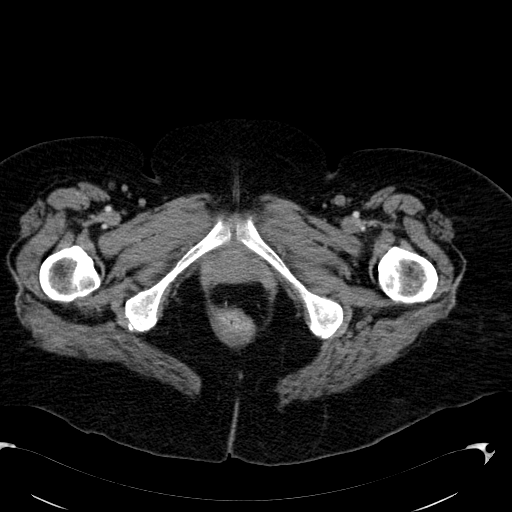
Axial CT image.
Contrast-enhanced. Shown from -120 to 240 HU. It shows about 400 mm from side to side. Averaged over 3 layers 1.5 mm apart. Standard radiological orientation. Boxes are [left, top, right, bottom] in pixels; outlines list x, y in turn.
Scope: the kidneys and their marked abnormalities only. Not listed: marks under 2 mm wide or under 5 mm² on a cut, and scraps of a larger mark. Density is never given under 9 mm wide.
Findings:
No kidney is on this slice, which lies about 22 cm below the level of the kidneys.